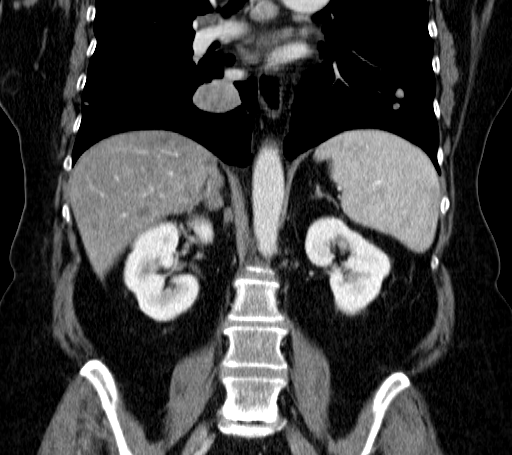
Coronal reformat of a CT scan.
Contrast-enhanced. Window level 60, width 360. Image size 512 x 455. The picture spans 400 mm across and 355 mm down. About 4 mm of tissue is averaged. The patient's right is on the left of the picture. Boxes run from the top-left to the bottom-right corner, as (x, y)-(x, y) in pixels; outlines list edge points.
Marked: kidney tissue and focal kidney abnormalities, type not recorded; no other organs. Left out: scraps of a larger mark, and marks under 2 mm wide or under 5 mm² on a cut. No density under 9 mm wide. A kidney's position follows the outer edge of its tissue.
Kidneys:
Right kidney tissue: in two parts, outline (163, 224) (174, 225) (178, 232) (178, 243) (173, 257) (174, 264) (168, 267) (163, 265) (158, 270) (159, 273) (164, 277) (164, 287) (172, 288) (175, 285) (174, 281) (177, 277) (180, 275) (191, 275) (195, 277) (197, 280) (198, 292) (197, 297) (192, 305) (177, 318) (169, 321) (157, 321) (149, 315) (147, 315) (142, 310) (137, 297) (125, 283) (124, 271) (128, 258) (138, 238) (147, 231) and outline (195, 221) (208, 221) (210, 223) (212, 229) (212, 238) (211, 241) (208, 244) (203, 244) (198, 238) (193, 224). Left kidney (303, 216)-(392, 316).
No focal abnormality is marked in either kidney on this image.